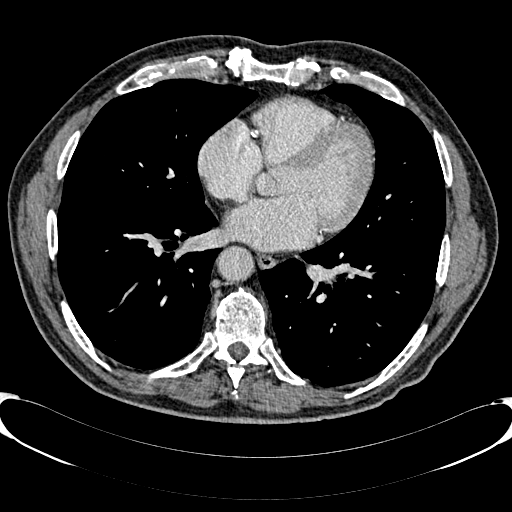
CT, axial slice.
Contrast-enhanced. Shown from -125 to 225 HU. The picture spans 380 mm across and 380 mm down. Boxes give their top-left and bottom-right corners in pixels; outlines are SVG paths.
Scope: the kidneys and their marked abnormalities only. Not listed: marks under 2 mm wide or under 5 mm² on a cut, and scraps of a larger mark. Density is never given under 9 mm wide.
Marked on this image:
The slice lies above the level of the kidneys, by about 10 cm; no kidney tissue is cut.